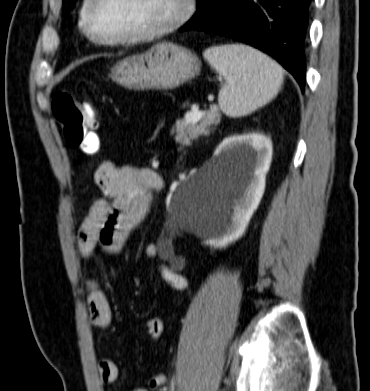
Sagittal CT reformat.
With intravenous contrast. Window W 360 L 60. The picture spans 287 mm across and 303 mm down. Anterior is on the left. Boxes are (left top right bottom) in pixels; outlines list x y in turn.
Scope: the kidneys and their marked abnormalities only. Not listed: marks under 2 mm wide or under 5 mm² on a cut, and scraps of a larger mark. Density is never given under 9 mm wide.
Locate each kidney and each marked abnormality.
The left renal parenchyma is at (203 131 274 248).
No abnormality is recorded in the left kidney on this cut.